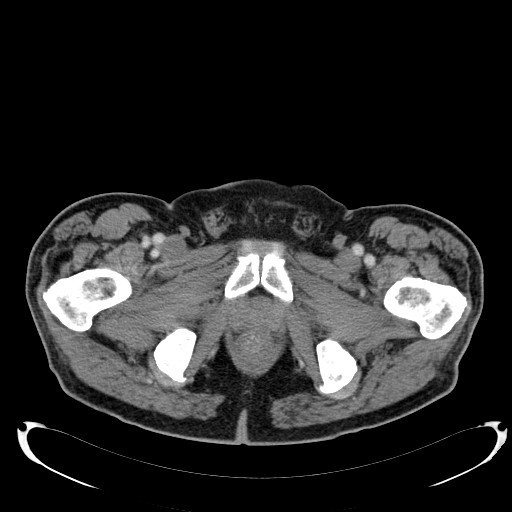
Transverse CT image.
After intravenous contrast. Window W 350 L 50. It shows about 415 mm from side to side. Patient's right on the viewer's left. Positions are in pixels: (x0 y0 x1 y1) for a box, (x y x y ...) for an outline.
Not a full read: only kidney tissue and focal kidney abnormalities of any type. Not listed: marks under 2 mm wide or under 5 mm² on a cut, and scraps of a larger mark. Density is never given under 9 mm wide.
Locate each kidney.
No kidney is on this slice, which lies roughly 20 cm below the level of the kidneys.
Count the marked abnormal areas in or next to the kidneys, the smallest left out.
None.